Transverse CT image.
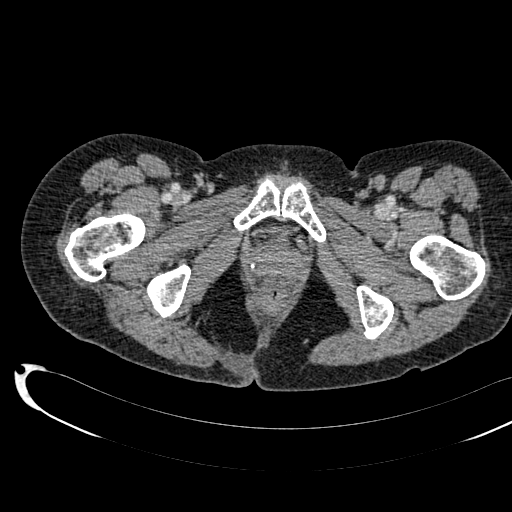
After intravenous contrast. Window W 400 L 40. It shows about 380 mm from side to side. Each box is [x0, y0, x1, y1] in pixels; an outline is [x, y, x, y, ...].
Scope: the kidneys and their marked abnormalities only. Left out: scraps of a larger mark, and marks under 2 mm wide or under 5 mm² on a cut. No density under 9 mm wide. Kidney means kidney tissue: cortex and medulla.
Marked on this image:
This slice is about 23 cm below the level of the kidneys and shows no kidney.